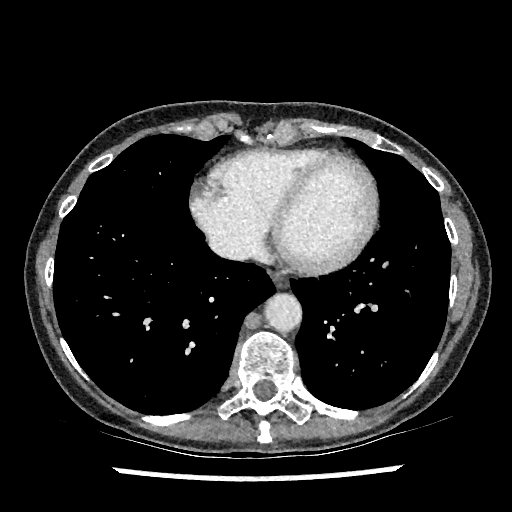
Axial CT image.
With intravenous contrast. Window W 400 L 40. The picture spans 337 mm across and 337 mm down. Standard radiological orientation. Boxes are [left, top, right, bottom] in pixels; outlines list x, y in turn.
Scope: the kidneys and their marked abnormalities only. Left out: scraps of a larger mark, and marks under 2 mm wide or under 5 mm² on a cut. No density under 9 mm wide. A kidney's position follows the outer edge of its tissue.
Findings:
This slice is about 6 cm above the level of the kidneys and shows no kidney.